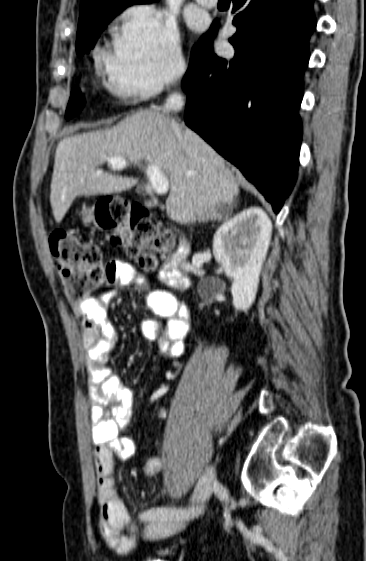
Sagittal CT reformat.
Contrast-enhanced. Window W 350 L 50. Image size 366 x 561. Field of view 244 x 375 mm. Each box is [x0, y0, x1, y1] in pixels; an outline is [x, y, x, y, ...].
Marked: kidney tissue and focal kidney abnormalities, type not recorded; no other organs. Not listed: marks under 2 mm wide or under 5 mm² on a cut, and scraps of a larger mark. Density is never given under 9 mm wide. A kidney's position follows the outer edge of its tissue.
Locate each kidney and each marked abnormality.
Right kidney tissue: [211, 205, 273, 312].